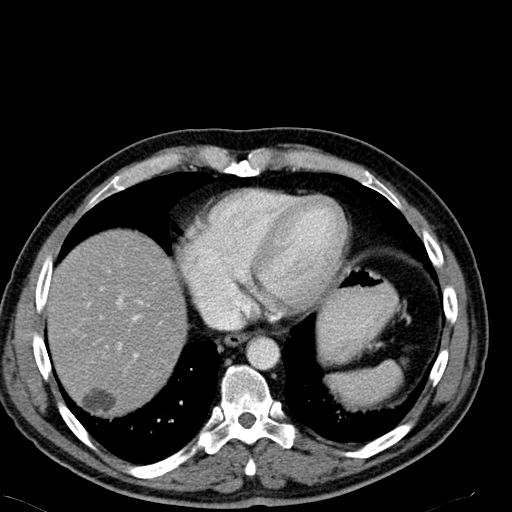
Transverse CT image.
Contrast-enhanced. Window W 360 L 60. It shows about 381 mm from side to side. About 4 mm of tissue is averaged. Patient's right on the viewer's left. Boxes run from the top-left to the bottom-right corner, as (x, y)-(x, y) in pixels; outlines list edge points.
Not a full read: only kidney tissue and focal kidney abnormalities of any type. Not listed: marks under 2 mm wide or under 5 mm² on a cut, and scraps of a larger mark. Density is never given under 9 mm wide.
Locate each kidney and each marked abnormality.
No kidney is on this slice, which lies roughly 8 cm above the level of the kidneys.